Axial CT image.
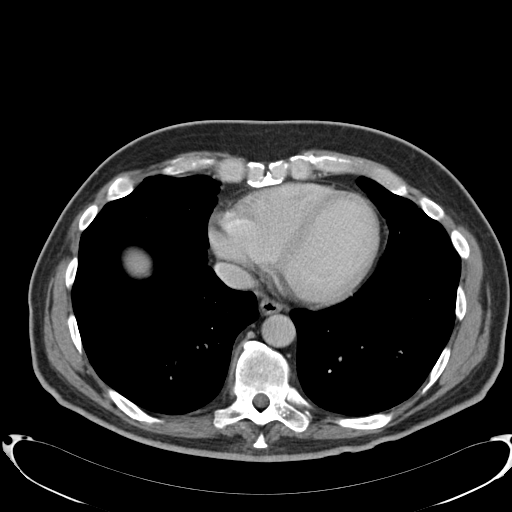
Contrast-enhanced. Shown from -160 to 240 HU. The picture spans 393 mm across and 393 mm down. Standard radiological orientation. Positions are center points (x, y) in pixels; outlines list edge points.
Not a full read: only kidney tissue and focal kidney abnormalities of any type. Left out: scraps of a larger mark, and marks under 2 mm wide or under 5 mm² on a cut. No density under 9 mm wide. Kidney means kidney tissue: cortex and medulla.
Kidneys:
This slice is roughly 9 cm above the level of the kidneys and shows no kidney.